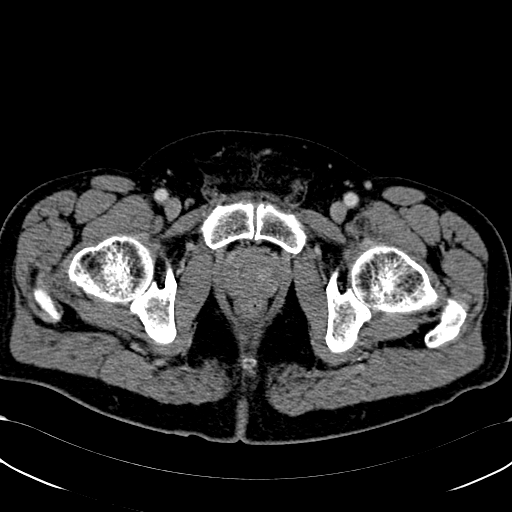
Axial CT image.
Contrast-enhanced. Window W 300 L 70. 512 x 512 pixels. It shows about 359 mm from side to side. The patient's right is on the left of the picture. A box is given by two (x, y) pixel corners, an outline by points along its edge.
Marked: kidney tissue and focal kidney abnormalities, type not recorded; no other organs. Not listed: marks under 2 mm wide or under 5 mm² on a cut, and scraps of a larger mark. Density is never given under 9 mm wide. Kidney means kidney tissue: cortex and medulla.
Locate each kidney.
The slice lies below the level of the kidneys, by about 17 cm; no kidney tissue is cut.
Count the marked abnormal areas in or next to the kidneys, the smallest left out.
None.